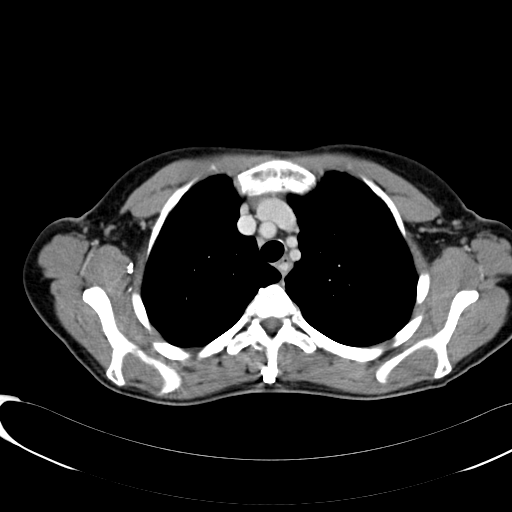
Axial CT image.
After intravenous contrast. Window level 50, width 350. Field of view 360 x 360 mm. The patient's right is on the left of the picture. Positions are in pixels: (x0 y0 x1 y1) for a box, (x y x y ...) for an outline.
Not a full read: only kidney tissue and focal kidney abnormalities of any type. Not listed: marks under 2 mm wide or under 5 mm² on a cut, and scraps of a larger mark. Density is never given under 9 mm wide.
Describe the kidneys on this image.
This slice is roughly 20 cm above the level of the kidneys and shows no kidney.